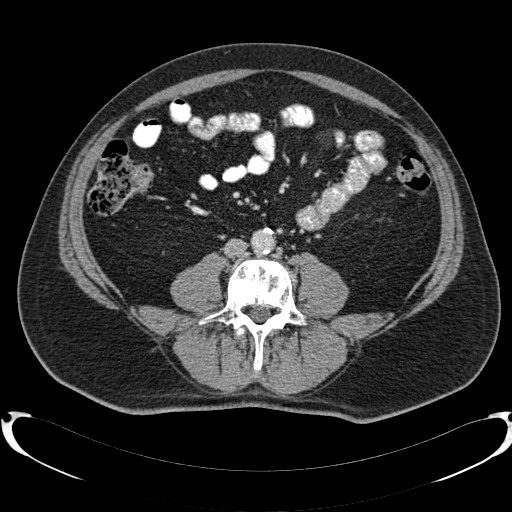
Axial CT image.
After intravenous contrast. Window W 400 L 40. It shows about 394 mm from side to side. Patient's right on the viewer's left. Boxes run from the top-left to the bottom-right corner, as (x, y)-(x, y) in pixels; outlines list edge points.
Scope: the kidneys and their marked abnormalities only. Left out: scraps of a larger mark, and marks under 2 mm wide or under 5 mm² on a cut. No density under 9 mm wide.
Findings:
This slice is less than 3 cm below the level of the kidneys and shows no kidney.